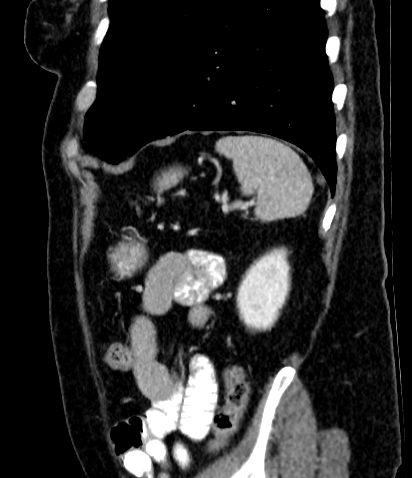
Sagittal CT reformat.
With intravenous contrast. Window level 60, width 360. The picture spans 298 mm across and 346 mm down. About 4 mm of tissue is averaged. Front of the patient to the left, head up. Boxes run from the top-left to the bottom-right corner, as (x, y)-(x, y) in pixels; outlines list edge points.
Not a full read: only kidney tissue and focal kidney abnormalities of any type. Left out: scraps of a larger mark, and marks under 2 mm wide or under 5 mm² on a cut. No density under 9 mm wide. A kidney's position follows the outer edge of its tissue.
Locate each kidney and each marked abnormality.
Left kidney tissue: outline (276, 250) (286, 253) (286, 262) (288, 267) (287, 279) (289, 290) (281, 313) (270, 327) (260, 330) (246, 325) (243, 314) (238, 307) (237, 297) (239, 289) (250, 268) (259, 259).
The left kidney shows no marked focal abnormality here.